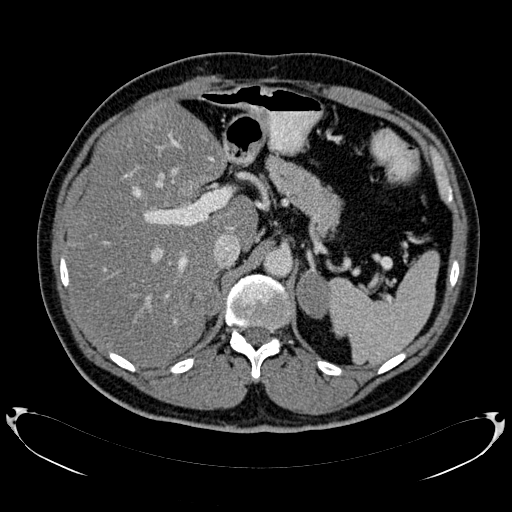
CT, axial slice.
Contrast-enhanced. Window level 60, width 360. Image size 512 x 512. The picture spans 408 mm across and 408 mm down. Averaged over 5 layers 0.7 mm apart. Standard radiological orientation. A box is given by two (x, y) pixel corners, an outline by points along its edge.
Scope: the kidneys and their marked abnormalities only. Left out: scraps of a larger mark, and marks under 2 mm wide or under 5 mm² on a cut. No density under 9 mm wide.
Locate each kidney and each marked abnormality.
This slice is less than 3 cm above the level of the kidneys and shows no kidney.